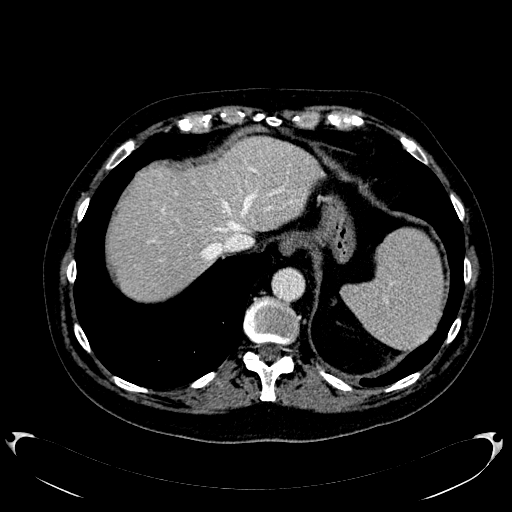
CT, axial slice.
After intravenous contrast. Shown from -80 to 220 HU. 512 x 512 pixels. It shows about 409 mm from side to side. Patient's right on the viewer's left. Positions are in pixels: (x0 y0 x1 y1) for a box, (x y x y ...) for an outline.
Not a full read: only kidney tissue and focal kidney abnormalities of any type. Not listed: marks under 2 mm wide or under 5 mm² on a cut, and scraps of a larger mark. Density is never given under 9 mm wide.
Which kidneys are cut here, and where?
This slice is less than 3 cm above the level of the kidneys and shows no kidney.
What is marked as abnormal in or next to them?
None.